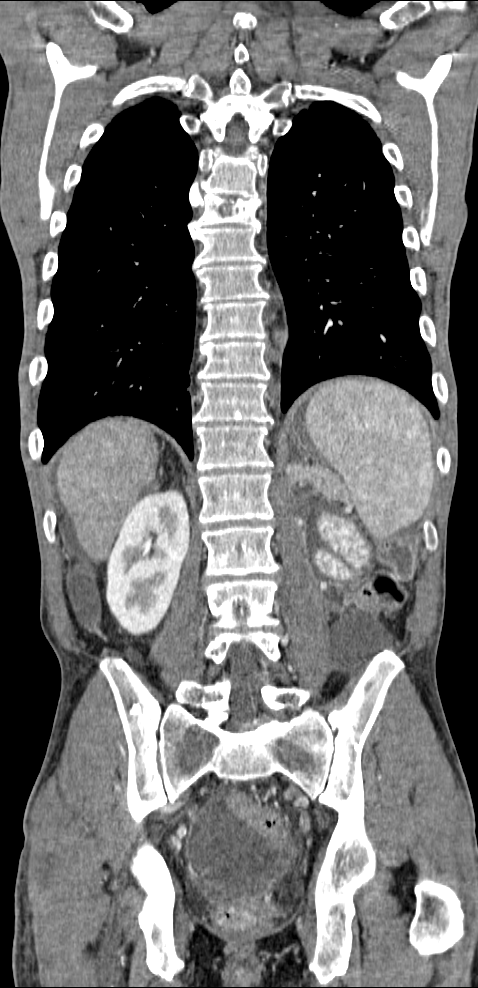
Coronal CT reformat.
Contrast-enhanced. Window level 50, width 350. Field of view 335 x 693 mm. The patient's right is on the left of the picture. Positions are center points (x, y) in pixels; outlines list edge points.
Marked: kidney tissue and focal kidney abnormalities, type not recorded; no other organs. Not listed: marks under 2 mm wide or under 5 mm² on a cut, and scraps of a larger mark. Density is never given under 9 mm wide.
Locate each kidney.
Right kidney tissue: outline (167, 490) (177, 490) (185, 499) (187, 514) (189, 516) (189, 545) (187, 547) (186, 556) (180, 568) (180, 575) (177, 581) (175, 592) (172, 596) (162, 620) (153, 631) (149, 631) (143, 635) (132, 635) (125, 631) (119, 625) (108, 603) (106, 589) (108, 587) (109, 558) (119, 538) (122, 524) (126, 519) (126, 516) (129, 514) (129, 512) (132, 510) (136, 503) (145, 498) (148, 494) (155, 494) (157, 492) (162, 493). The left kidney is not seen on this cut.
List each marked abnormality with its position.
The right kidney shows no marked abnormality here.